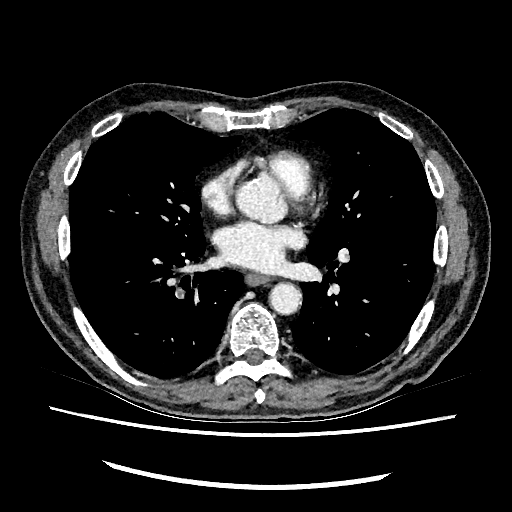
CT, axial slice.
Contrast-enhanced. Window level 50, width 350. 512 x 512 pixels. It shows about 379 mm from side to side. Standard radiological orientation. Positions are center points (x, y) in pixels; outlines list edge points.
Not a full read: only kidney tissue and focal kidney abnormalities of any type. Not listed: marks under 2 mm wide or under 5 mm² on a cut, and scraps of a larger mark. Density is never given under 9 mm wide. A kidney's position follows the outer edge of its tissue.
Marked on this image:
No kidney is on this slice, which lies roughly 12 cm above the level of the kidneys.